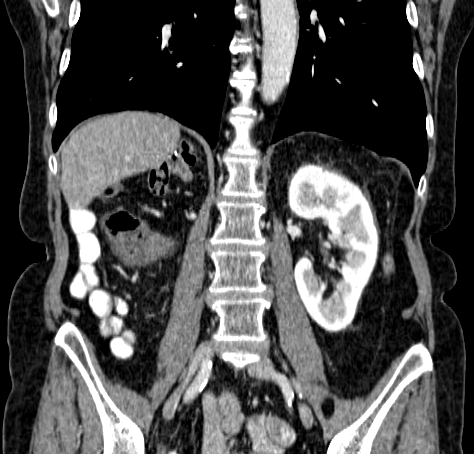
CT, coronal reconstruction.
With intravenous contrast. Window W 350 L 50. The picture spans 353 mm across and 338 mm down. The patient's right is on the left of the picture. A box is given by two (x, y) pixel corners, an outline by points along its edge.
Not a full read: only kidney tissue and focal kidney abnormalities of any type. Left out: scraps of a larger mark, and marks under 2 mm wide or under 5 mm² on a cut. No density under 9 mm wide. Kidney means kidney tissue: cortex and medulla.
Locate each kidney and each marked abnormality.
The right renal fossa holds no kidney. Left kidney tissue: outline (306, 163) (314, 163) (329, 171) (334, 171) (338, 175) (343, 175) (356, 184) (370, 204) (375, 227) (378, 232) (378, 255) (376, 258) (374, 270) (371, 273) (370, 280) (367, 283) (366, 288) (363, 290) (362, 296) (359, 299) (358, 304) (356, 306) (354, 320) (347, 328) (339, 333) (329, 333) (309, 314) (307, 308) (301, 300) (296, 284) (295, 266) (298, 260) (306, 256) (313, 262) (313, 269) (316, 275) (320, 278) (321, 285) (325, 287) (323, 293) (324, 297) (328, 298) (332, 296) (336, 289) (336, 284) (341, 279) (341, 269) (343, 267) (345, 255) (348, 251) (347, 249) (344, 247) (343, 237) (339, 234) (334, 234) (326, 220) (323, 218) (299, 218) (295, 216) (290, 209) (289, 188) (291, 186) (294, 172).
The left kidney shows no marked focal lesion here.